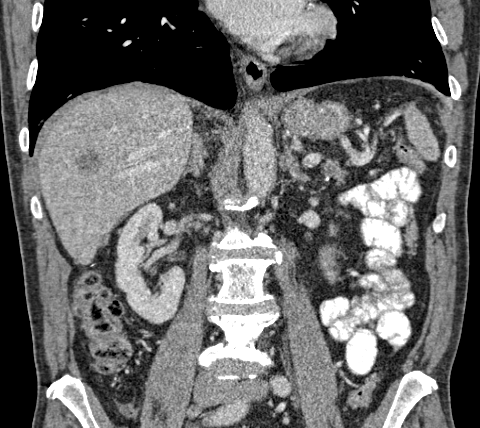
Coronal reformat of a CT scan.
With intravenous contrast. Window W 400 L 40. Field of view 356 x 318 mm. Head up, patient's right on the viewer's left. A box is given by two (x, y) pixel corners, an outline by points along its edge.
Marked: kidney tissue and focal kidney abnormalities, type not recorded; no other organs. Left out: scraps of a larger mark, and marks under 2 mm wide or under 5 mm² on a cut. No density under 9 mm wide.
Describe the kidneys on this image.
Right kidney (114, 203)-(187, 326). Left kidney tissue: (317, 244)-(340, 284).
No abnormality is recorded in the left kidney on this cut.